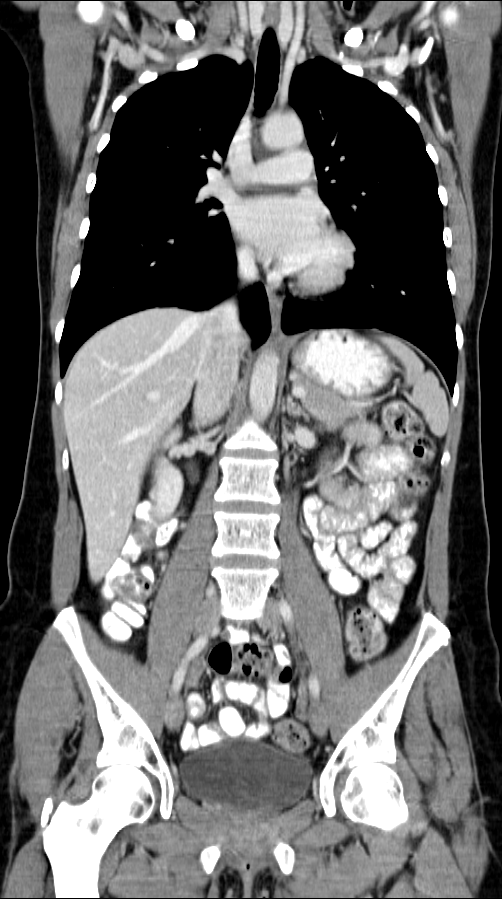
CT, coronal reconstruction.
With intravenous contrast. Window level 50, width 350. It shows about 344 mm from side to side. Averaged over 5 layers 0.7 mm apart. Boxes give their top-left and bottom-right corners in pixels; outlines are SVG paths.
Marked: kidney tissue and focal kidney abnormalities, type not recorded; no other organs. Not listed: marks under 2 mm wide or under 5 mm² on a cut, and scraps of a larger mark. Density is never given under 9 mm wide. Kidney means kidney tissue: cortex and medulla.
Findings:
Right kidney tissue: in two parts, outline M160 459H167L172 467L179 473L182 478V494L179 503L174 511L166 517L158 516L155 512L156 501L154 495L156 482V469Z and outline M174 430H178L180 432V437L177 446H174L172 448H173L184 449L186 452L182 455H178L175 457H169L163 448V443L166 439L167 435Z. The left kidney is not seen on this cut.
The right kidney shows no marked focal abnormality here.